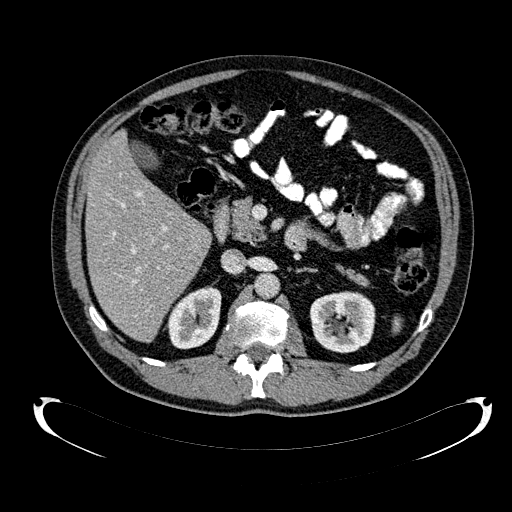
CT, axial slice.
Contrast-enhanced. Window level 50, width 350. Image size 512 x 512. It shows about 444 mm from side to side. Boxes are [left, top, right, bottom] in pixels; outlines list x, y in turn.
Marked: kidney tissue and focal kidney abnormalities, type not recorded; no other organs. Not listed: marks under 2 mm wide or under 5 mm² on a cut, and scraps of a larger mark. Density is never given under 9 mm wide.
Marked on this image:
Right kidney tissue: [166, 285, 223, 351], at the level of its upper pole. Left kidney tissue: [309, 290, 377, 354], at the level of its upper pole.
No focal abnormality is marked in either kidney on this image.